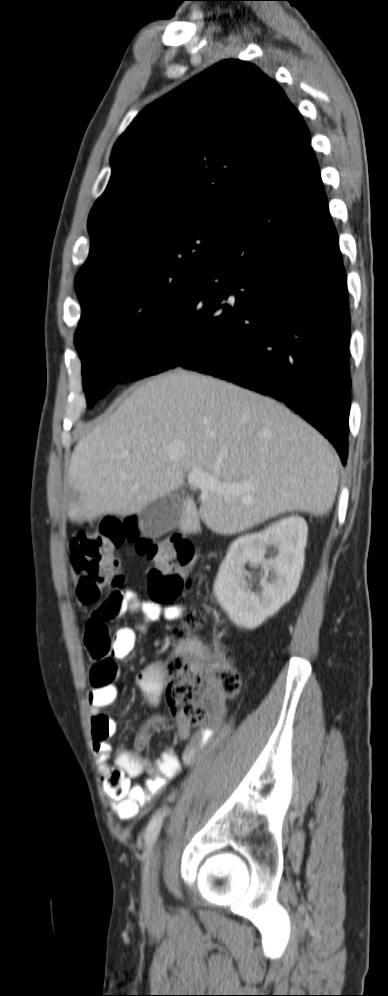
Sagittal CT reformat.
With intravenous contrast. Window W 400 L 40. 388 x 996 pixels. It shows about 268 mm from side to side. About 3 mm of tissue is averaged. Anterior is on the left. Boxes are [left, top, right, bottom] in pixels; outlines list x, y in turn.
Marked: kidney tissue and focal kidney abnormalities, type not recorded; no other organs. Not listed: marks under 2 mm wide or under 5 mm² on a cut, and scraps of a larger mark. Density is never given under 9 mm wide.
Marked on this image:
Right kidney [212, 515, 309, 631].